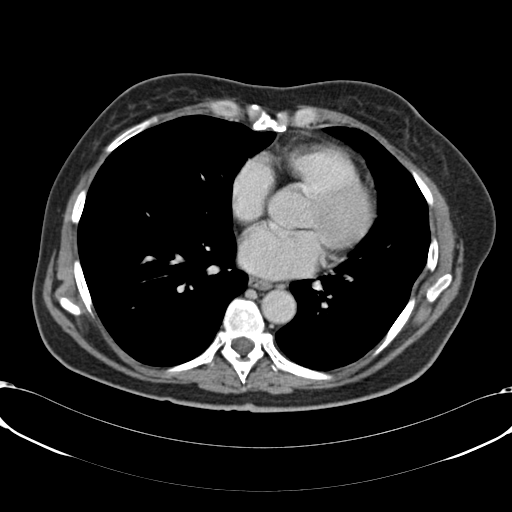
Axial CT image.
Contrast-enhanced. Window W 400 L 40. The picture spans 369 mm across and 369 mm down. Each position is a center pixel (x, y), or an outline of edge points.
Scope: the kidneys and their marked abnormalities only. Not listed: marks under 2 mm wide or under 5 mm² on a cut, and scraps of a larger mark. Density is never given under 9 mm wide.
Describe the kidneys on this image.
The slice lies above the level of the kidneys, by roughly 10 cm; no kidney tissue is cut.